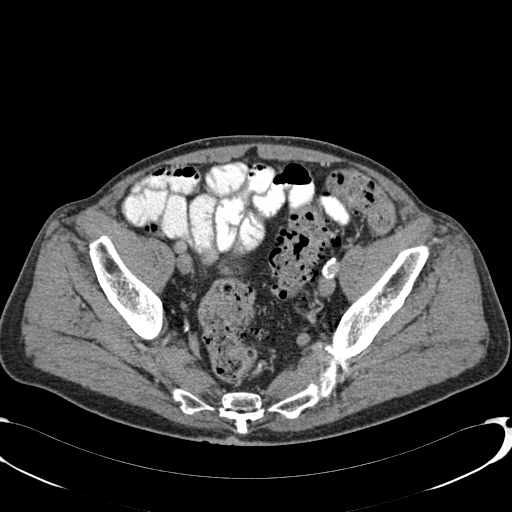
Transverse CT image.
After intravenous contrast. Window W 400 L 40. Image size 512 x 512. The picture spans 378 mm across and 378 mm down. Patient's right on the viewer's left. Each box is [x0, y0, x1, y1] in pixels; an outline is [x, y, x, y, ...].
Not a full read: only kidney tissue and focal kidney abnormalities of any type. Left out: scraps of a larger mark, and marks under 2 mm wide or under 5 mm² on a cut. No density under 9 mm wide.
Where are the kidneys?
The slice lies below the level of the kidneys, by about 8 cm; no kidney tissue is cut.
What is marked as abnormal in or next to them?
None.